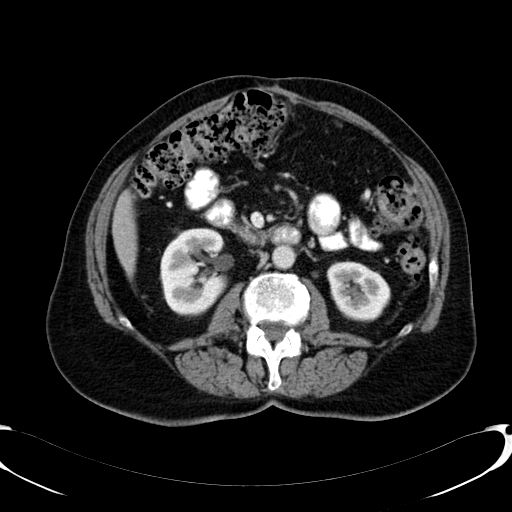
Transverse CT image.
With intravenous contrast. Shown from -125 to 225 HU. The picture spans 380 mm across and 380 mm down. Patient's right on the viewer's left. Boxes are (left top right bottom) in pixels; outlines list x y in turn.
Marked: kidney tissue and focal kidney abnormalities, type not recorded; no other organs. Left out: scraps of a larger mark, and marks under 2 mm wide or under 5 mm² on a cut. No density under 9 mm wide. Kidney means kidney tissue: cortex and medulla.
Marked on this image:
Right kidney (159 227 228 317); the slice crosses its interpolar region. The left renal parenchyma is at (325 259 393 323), at the level of its lower pole.
No focal abnormality is marked in the left kidney on this image.